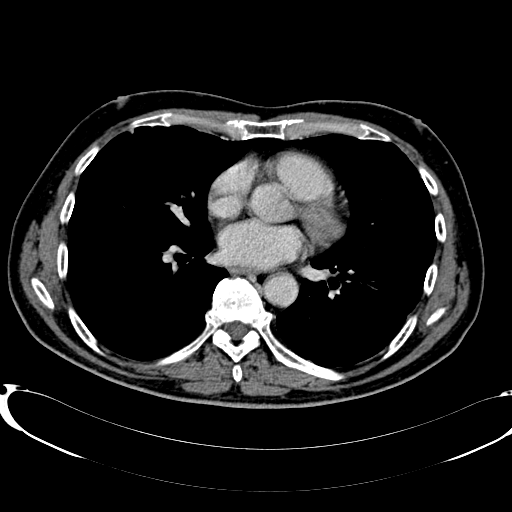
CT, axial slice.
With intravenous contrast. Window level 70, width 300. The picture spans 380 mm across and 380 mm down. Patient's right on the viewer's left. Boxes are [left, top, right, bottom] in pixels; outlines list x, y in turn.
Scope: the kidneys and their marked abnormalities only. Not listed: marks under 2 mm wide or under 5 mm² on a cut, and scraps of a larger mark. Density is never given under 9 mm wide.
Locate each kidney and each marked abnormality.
No kidney is on this slice, which lies about 16 cm above the level of the kidney.